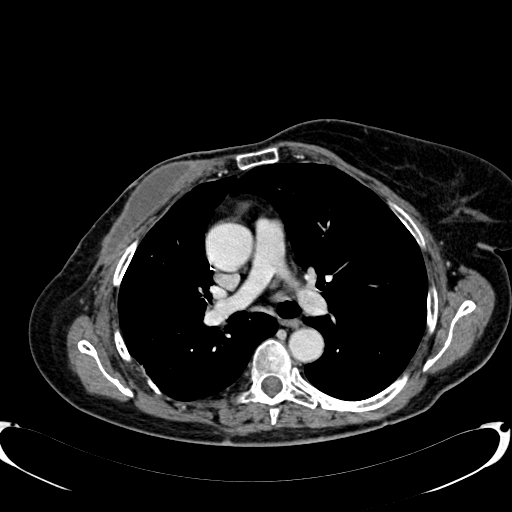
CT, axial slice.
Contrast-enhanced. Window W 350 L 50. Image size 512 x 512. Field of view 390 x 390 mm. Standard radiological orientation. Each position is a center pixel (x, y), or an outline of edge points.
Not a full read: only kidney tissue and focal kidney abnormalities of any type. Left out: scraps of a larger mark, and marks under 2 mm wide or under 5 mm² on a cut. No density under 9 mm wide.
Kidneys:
The slice lies above the level of the kidney, by about 16 cm; no kidney tissue is cut.